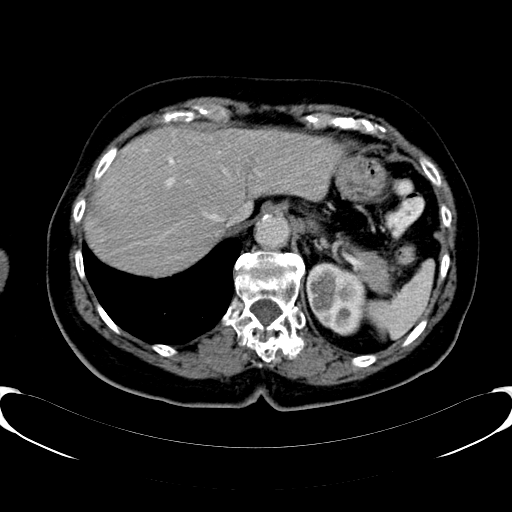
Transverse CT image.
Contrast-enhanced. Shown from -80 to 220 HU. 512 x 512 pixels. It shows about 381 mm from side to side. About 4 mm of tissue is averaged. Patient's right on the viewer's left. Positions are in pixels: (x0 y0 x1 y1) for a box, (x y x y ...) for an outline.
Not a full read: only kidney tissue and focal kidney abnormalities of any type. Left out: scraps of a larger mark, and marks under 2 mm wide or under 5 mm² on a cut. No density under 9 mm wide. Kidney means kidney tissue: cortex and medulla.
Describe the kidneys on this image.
The right kidney is not seen on this cut. Left kidney tissue: outline (319 265 336 266 343 272 356 276 363 284 365 292 361 302 361 322 359 326 350 333 343 334 327 327 323 322 319 320 316 314 311 309 306 289 307 278 311 270), at the level of its upper third.
- 9 x 8 mm lesion of the left kidney, posterolateral part, at (338 307 352 320).